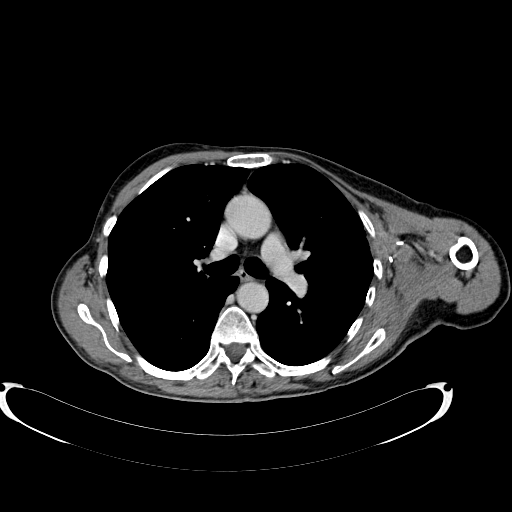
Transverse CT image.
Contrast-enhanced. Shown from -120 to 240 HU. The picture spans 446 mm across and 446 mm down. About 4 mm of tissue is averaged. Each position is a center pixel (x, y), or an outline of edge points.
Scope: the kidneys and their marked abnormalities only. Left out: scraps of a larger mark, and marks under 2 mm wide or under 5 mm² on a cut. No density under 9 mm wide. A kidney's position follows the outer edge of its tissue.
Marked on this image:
The slice lies above the level of the kidneys, by roughly 18 cm; no kidney tissue is cut.